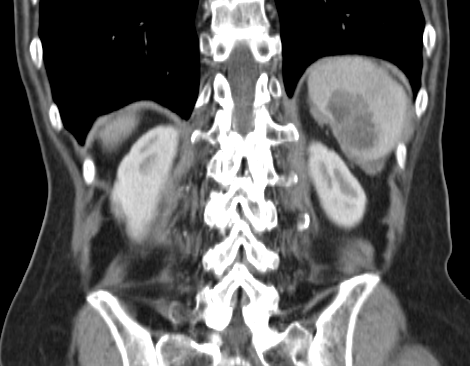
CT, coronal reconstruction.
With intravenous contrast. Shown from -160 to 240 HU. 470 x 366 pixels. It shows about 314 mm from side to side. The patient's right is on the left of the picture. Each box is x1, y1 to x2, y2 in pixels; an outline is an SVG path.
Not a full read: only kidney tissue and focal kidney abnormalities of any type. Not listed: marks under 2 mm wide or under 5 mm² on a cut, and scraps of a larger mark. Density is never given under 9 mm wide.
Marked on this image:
The right renal parenchyma is at x1=110 y1=124 x2=179 y2=240. The left renal parenchyma is at x1=307 y1=142 x2=368 y2=229.
No focal abnormality is marked in either kidney on this image.